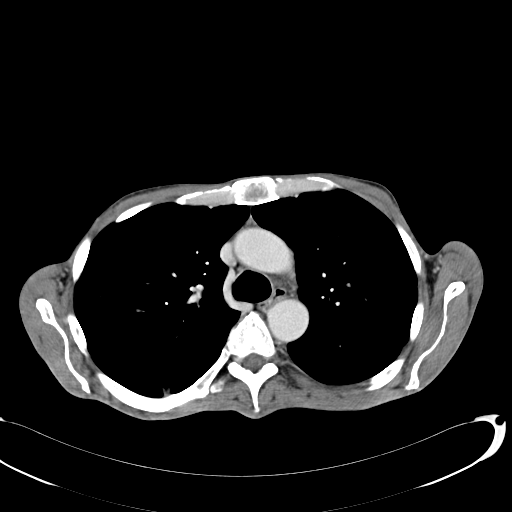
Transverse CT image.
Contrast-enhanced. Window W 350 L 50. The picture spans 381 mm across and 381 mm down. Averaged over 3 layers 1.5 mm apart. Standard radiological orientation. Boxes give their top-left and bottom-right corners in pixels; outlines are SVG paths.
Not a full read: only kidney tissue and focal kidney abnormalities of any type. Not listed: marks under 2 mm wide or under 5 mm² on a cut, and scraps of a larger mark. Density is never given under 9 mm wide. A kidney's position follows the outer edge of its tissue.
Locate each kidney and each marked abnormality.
No kidney is on this slice, which lies roughly 24 cm above the level of the kidney.